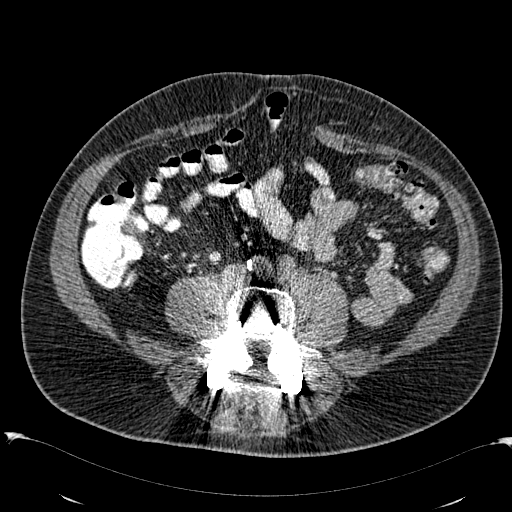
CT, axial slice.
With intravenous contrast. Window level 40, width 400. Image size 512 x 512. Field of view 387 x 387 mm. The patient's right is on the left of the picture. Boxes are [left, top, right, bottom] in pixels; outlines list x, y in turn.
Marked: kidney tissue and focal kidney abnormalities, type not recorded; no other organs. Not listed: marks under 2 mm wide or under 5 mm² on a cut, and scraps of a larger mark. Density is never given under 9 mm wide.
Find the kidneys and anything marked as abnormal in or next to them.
No kidney is on this slice, which lies roughly 3 cm below the level of the kidneys.